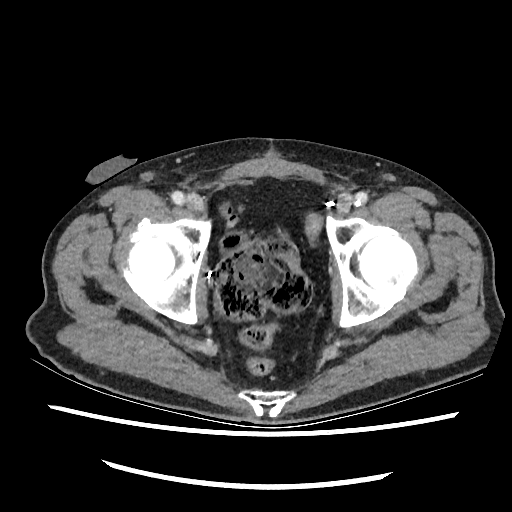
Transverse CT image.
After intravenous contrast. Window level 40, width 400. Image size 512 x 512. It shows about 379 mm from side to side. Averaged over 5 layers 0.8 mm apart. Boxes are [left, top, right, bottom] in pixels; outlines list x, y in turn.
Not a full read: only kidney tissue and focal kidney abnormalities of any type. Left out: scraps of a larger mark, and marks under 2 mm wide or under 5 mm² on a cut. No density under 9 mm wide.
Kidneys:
The slice lies below the level of the kidneys, by about 17 cm; no kidney tissue is cut.